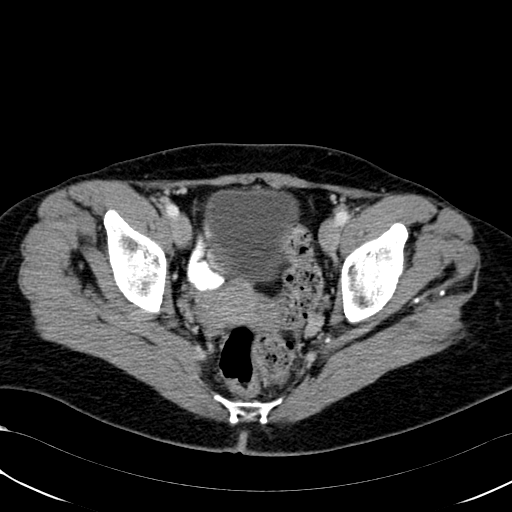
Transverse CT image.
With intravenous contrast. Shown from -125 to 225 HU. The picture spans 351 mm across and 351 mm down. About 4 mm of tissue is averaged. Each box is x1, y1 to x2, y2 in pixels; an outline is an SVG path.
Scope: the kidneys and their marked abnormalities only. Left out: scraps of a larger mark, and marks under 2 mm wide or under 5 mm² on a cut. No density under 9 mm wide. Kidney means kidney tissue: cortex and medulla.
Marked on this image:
This slice is about 15 cm below the level of the kidneys and shows no kidney.